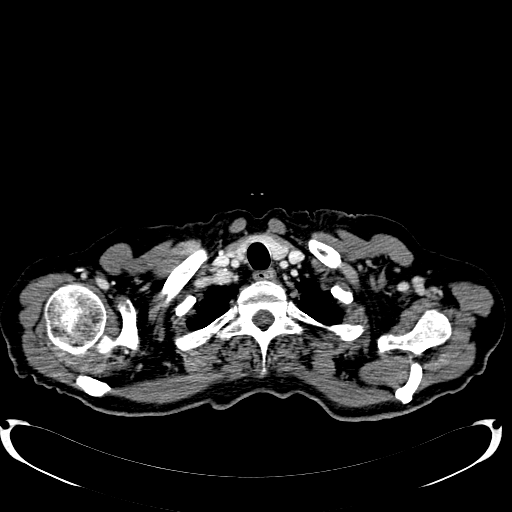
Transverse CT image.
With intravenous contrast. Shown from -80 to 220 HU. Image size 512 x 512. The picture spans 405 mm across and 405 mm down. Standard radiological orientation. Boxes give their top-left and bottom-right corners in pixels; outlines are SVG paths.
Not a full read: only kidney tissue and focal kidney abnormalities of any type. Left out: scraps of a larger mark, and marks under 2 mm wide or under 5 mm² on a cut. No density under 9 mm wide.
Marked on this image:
This slice is roughly 28 cm above the level of the kidney and shows no kidney.